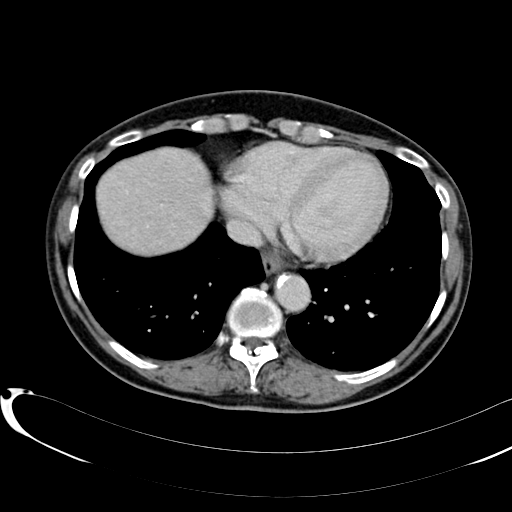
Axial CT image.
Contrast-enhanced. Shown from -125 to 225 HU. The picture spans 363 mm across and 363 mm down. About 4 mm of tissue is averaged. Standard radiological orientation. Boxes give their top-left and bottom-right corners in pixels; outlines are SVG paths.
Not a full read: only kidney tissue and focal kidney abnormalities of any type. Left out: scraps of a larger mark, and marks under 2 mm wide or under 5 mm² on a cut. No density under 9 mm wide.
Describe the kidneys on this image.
The slice lies above the level of the kidneys, by about 7 cm; no kidney tissue is cut.